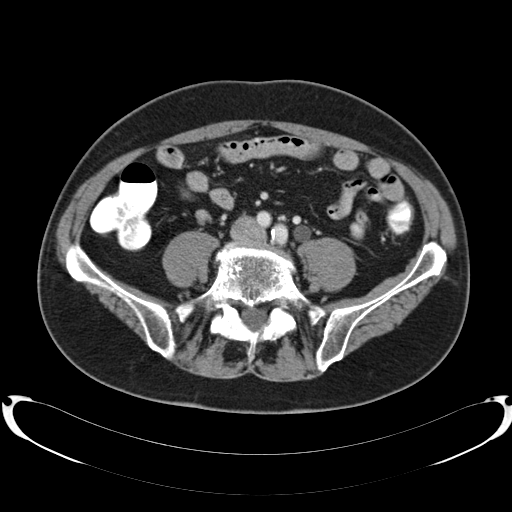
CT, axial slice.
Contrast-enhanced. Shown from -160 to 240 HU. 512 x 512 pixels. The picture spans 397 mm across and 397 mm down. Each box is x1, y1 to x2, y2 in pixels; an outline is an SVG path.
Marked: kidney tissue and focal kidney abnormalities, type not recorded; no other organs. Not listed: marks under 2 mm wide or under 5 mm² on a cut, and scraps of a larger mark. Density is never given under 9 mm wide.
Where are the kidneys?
This slice is roughly 3 cm below the level of the kidneys and shows no kidney.
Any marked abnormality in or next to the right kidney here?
No.
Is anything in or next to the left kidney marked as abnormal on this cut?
No.